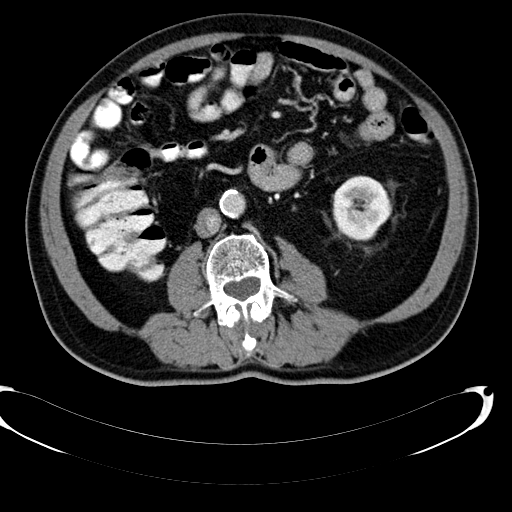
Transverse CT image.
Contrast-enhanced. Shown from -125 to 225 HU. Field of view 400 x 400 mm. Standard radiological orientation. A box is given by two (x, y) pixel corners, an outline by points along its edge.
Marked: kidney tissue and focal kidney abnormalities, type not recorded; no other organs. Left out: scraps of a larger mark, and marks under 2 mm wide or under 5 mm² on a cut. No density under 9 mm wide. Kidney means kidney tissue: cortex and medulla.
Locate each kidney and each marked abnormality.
The right kidney is not seen on this cut. The left renal parenchyma is at (332, 174)-(392, 241), at the level of its lower third.
No focal lesion is recorded in the left kidney on this cut.